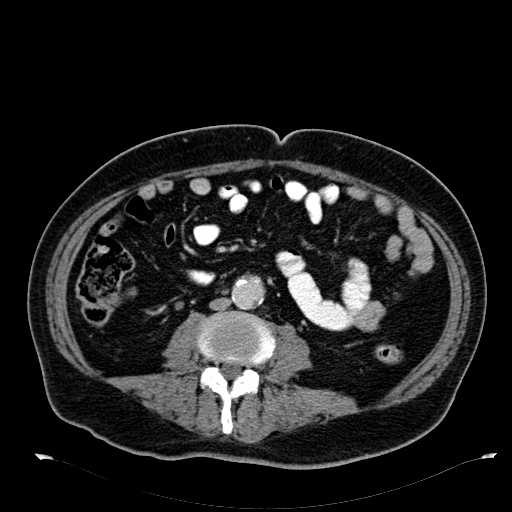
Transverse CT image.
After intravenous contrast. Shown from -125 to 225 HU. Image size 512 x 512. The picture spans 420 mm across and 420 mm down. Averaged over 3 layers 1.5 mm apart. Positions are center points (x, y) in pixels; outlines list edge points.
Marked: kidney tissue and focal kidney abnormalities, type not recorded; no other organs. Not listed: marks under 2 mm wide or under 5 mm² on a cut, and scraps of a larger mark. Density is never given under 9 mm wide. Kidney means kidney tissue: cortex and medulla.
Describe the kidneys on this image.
No kidney is on this slice, which lies less than 3 cm below the level of the kidneys.